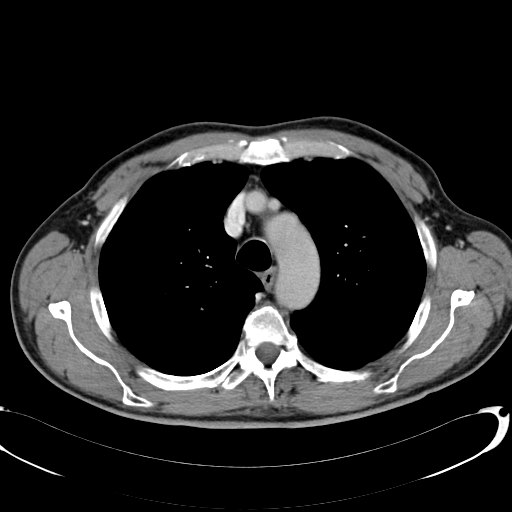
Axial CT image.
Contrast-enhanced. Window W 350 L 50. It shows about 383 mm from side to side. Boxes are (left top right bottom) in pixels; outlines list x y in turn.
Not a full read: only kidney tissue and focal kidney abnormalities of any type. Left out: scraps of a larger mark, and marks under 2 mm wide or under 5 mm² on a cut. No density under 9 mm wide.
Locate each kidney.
The slice lies above the level of the kidneys, by about 23 cm; no kidney tissue is cut.
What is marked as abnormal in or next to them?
None.